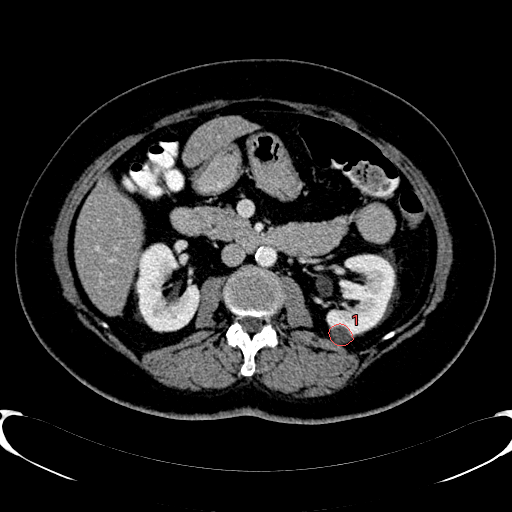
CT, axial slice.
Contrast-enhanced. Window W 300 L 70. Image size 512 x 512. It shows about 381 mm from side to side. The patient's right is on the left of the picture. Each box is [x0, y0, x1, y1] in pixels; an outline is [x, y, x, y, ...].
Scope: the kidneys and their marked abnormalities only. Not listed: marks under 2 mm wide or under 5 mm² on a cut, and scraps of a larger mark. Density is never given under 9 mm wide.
Right kidney tissue: [135, 243, 202, 333]. Left kidney tissue: outline [360, 255, 375, 255, 383, 258, 392, 268, 395, 280, 385, 311, 379, 322, 371, 329, 351, 338, 350, 333, 343, 326, 340, 325, 331, 329, 326, 317, 331, 311, 340, 309, 342, 310, 351, 307, 359, 301, 357, 299, 346, 299, 343, 293, 343, 285, 346, 282, 352, 282, 356, 285, 362, 285, 364, 283, 364, 280, 360, 276, 356, 273, 349, 271, 346, 268, 346, 262, 350, 258], cut through its interpolar region.
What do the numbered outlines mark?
1. The left kidney has a focal lesion of 17 by 14 mm, posteromedial part, about 20 HU inside, lower than the kidney tissue beside it (about 170 HU).